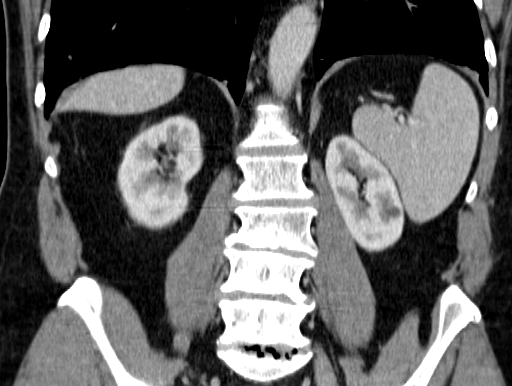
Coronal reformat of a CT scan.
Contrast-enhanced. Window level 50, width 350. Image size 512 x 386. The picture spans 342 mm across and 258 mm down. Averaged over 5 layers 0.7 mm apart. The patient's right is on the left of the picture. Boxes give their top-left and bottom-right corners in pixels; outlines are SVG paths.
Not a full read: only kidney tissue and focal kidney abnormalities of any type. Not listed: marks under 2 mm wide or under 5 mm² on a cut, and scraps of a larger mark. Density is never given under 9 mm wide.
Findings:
Right kidney tissue: x1=117 y1=113 x2=204 y2=230. The left renal parenchyma is at x1=323 y1=133 x2=406 y2=253.
| Finding and side | Description | Size on this cut | Attenuation | Position |
|---|---|---|---|---|
| focal lesion, left kidney | lateral interpolar region | 10 x 8 mm | - | x1=385 y1=204 x2=401 y2=219 |
No focal abnormality is marked in the right kidney on this image.